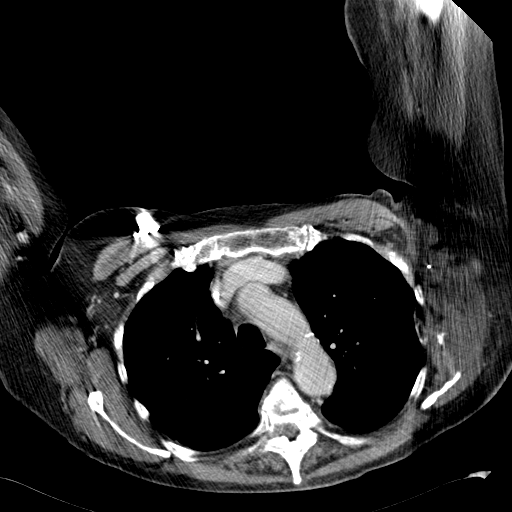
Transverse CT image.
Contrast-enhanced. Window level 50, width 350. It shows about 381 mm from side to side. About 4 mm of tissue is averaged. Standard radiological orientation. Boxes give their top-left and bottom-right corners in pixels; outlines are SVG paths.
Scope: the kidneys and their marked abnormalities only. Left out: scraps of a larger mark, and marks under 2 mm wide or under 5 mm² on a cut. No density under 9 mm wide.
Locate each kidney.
This slice is about 15 cm above the level of the kidneys and shows no kidney.
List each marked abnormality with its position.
None.